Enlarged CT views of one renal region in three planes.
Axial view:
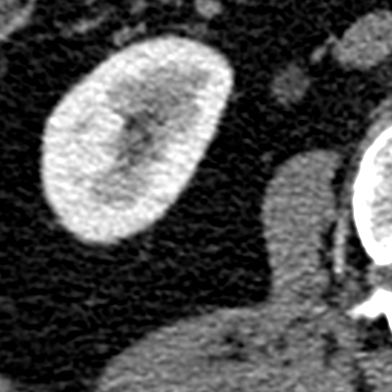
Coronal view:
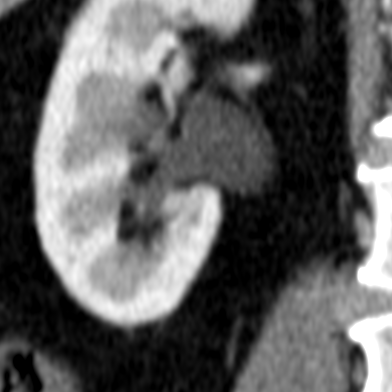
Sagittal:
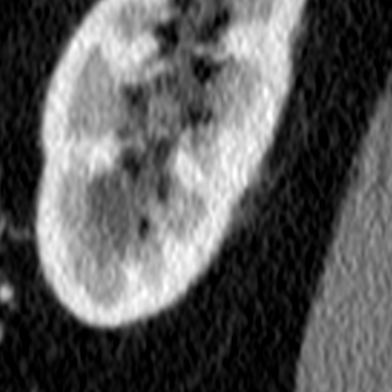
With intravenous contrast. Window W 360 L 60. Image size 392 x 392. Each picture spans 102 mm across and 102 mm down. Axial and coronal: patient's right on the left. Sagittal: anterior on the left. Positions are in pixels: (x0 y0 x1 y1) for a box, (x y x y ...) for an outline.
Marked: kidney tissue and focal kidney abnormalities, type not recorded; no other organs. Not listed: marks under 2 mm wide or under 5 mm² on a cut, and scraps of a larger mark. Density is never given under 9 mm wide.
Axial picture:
Right kidney tissue: (41 33 239 245), at the level of its lower pole.
The right kidney shows no marked abnormality here.
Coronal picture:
The right renal parenchyma is at (31 0 254 330) (cut off by the picture's edge).
No focal abnormality is marked in the right kidney on this image.
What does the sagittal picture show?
Right kidney tissue: (32 0 308 336) (partly outside the picture).
No abnormality is recorded in the right kidney on this cut.